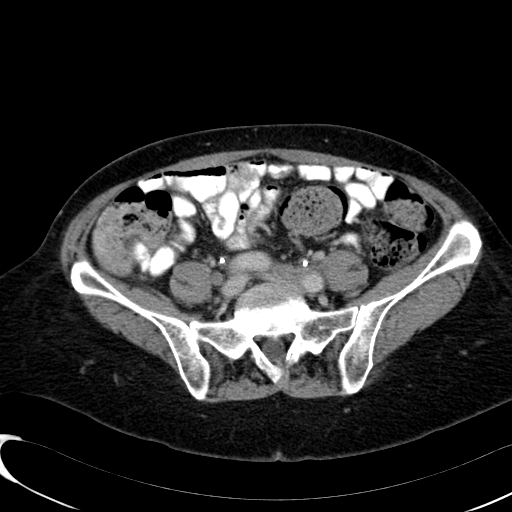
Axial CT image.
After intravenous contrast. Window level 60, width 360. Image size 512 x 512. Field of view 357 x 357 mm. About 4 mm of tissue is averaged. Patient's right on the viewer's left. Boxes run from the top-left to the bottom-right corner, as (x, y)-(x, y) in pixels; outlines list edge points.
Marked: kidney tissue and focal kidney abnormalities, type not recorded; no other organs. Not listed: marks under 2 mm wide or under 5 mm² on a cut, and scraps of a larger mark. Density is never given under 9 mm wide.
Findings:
This slice is roughly 6 cm below the level of the kidneys and shows no kidney.